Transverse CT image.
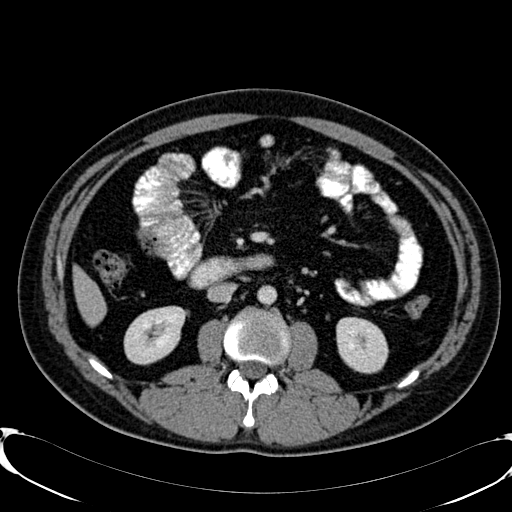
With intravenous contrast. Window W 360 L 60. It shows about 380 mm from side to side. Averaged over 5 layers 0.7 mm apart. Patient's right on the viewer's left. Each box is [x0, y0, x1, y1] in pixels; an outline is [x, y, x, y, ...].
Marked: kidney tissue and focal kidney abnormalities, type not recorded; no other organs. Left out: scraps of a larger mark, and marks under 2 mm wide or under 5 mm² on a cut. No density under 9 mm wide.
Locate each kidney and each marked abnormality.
Right kidney tissue: outline [168, 306, 179, 306, 186, 313, 185, 323, 183, 324, 181, 330, 181, 337, 179, 338, 178, 345, 175, 347, 174, 350, 169, 353, 166, 357, 161, 358, 160, 360, 155, 362, 151, 362, 150, 364, 139, 364, 138, 362, 132, 361, 128, 357, 127, 358, 124, 349, 124, 336, 133, 321, 136, 318, 138, 318, 141, 314, 146, 313, 147, 311], cut through its lower third. Left kidney tissue: outline [344, 318, 365, 319, 379, 327, 383, 333, 387, 342, 388, 352, 384, 365, 377, 372, 359, 372, 347, 365, 341, 358, 337, 346, 337, 325, 338, 322]; the slice crosses its lower third.
No focal abnormality is marked in either kidney on this image.